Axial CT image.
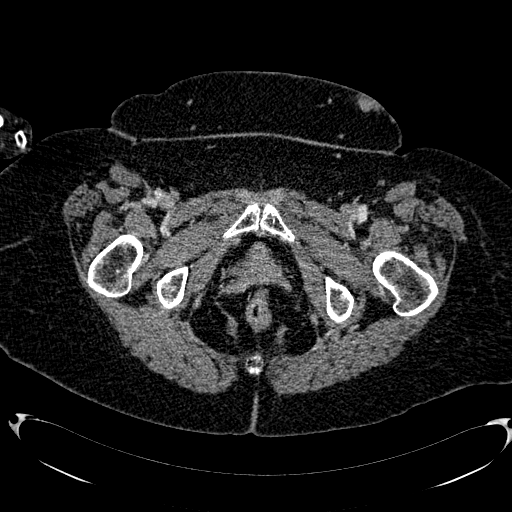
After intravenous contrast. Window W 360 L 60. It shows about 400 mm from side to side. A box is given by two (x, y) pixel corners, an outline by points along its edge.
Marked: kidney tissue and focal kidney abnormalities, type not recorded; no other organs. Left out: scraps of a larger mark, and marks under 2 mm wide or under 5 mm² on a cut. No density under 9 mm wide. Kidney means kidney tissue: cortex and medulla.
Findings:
No kidney is on this slice, which lies roughly 16 cm below the level of the kidneys.